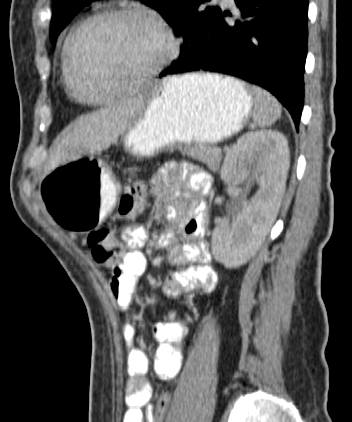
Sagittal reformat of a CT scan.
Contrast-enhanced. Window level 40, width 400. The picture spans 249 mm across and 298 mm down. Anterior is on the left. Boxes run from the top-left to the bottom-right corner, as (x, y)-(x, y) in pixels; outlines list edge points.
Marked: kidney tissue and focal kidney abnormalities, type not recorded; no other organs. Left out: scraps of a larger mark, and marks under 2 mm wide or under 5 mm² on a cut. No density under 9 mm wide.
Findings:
The left renal parenchyma is at (209, 130)-(292, 269).
No abnormality is recorded in the left kidney on this cut.